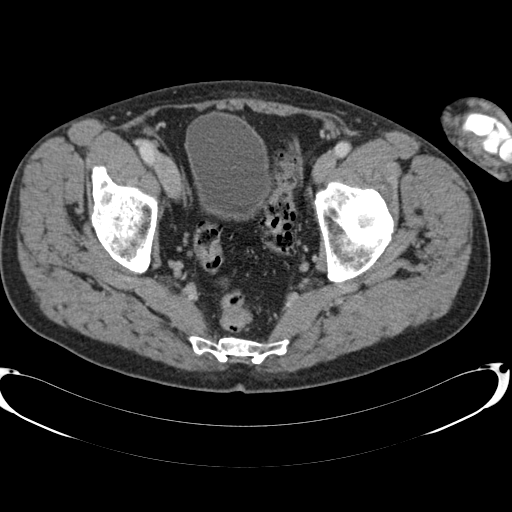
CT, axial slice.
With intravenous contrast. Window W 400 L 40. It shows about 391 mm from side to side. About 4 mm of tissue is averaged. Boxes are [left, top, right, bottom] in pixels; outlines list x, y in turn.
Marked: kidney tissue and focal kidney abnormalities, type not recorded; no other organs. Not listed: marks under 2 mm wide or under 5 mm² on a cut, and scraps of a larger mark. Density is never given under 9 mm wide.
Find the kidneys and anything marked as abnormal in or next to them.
No kidney is on this slice, which lies roughly 14 cm below the level of the kidneys.